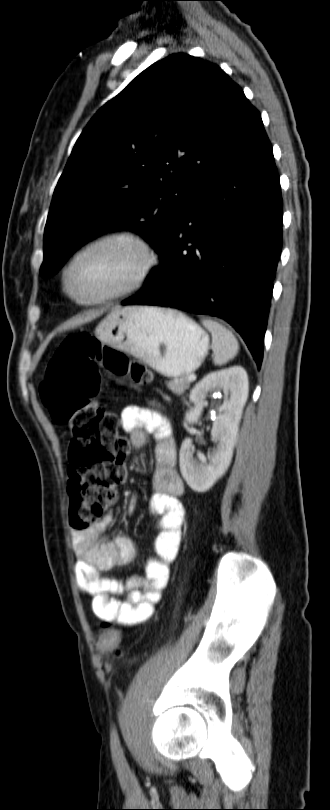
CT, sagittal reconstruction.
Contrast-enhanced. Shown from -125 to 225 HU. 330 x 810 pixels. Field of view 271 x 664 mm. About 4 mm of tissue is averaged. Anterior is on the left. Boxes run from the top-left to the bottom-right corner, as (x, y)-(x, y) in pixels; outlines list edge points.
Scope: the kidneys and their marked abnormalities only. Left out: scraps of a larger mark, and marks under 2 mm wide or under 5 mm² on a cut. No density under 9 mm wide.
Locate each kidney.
The left renal parenchyma is at (177, 364)-(250, 495).
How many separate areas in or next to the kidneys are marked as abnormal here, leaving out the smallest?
None.
No lesion is recorded in the left kidney on this cut.